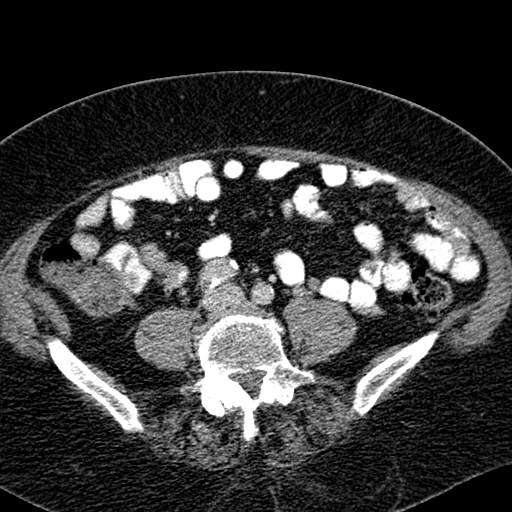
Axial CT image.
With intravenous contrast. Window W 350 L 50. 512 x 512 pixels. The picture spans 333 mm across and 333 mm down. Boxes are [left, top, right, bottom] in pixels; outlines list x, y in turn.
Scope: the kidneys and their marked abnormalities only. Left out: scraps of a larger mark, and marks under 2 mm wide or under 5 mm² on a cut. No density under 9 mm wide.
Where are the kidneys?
The slice lies below the level of the kidneys, by roughly 3 cm; no kidney tissue is cut.
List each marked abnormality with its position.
None.